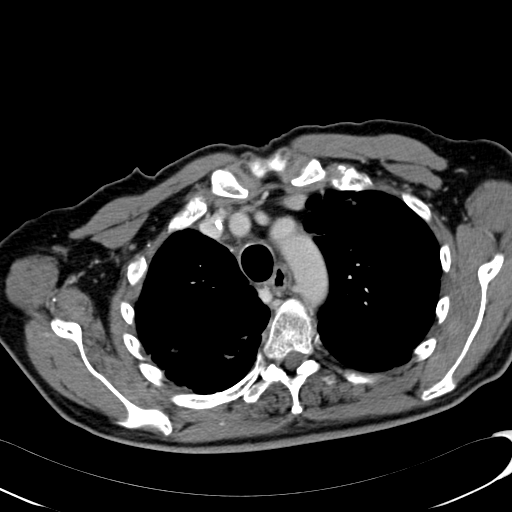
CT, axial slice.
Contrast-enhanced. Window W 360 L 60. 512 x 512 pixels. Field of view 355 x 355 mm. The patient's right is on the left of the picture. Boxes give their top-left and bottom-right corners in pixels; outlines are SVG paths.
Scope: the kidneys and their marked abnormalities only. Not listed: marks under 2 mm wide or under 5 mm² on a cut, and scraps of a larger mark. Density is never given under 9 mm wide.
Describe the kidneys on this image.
This slice is roughly 20 cm above the level of the kidneys and shows no kidney.